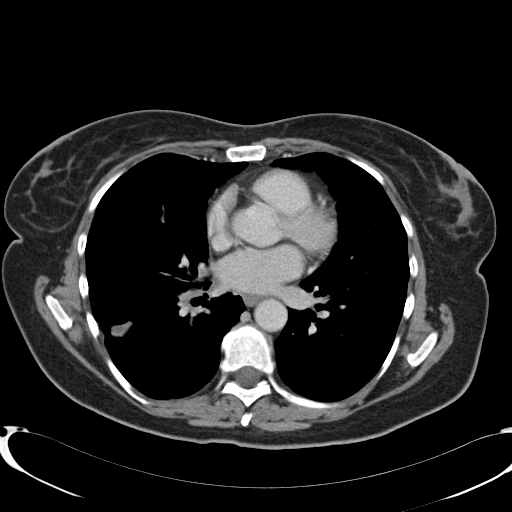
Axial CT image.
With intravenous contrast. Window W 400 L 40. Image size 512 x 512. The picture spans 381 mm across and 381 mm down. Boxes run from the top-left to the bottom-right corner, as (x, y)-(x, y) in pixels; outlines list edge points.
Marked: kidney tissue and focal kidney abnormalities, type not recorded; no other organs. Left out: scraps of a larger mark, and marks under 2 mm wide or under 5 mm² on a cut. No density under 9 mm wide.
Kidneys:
This slice is about 11 cm above the level of the kidneys and shows no kidney.